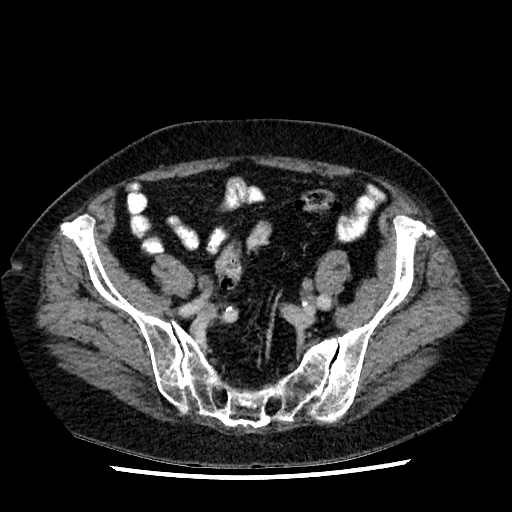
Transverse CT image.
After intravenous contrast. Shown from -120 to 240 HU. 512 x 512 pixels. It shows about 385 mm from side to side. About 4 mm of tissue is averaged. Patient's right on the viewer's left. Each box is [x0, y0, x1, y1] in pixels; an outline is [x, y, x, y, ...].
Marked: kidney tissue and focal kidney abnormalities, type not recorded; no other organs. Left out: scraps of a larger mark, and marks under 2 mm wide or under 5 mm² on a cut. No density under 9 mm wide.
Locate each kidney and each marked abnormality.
No kidney is on this slice, which lies roughly 9 cm below the level of the kidneys.